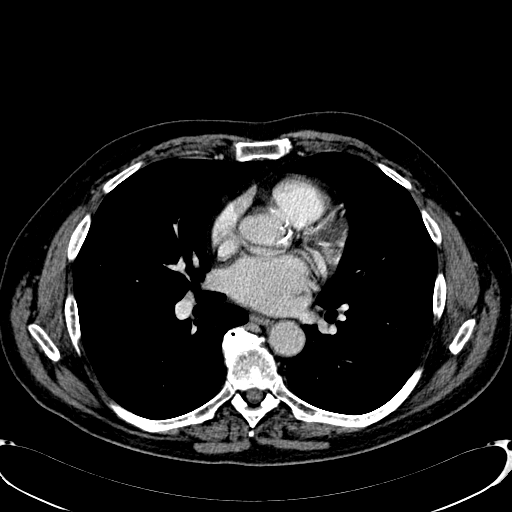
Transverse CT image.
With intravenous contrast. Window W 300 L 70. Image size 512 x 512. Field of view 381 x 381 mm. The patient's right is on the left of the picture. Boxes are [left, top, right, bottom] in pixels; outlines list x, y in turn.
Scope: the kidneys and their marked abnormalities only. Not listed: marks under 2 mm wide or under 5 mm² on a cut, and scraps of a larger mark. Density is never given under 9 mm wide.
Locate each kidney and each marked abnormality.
No kidney is on this slice, which lies about 15 cm above the level of the kidneys.